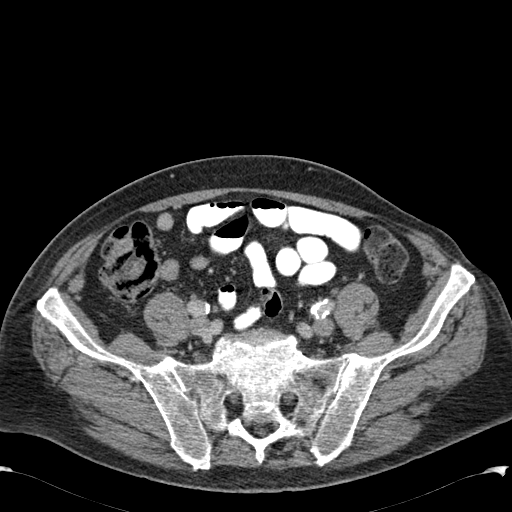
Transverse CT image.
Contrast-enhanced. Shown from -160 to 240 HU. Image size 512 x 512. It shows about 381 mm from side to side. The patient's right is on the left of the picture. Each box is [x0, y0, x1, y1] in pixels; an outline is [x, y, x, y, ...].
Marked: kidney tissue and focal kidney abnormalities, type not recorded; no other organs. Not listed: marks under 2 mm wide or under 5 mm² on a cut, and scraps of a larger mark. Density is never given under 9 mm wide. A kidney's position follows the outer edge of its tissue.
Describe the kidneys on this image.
No kidney is on this slice, which lies roughly 9 cm below the level of the kidneys.